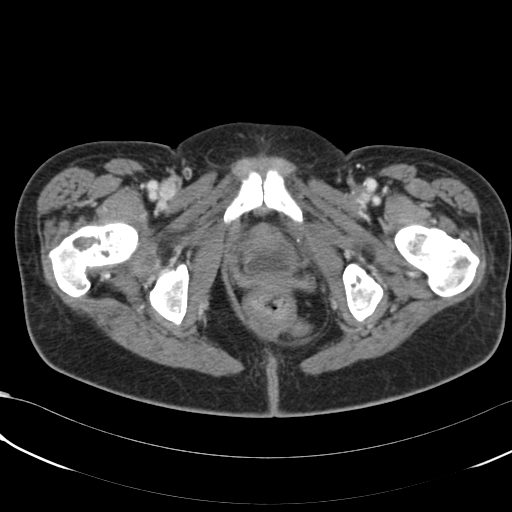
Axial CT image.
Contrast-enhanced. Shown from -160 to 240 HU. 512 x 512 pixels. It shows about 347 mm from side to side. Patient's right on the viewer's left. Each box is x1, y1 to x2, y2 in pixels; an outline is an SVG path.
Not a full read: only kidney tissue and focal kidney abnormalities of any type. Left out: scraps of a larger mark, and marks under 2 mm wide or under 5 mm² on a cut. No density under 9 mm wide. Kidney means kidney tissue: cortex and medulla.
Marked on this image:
No kidney is on this slice, which lies about 17 cm below the level of the kidneys.